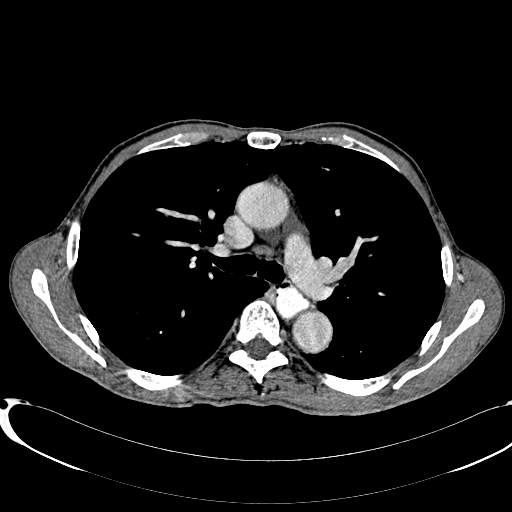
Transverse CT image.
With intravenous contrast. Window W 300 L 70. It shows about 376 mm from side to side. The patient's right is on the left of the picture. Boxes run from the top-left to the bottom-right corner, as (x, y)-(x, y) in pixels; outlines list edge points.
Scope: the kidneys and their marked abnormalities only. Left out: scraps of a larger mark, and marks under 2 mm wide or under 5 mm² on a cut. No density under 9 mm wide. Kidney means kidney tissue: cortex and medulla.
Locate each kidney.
This slice is roughly 15 cm above the level of the kidneys and shows no kidney.
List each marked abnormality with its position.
None.